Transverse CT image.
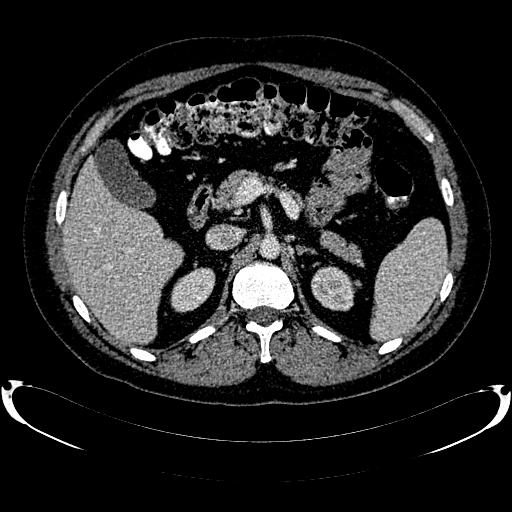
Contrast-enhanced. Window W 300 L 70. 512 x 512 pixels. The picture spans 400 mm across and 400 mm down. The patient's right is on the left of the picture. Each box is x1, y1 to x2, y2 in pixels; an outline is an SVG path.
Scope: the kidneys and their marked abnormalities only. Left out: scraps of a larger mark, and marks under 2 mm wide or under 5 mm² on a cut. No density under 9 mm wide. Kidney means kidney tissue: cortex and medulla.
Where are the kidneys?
The right renal parenchyma is at x1=170 y1=267 x2=217 y2=313, cut through its upper pole. Left kidney tissue: x1=309 y1=266 x2=355 y2=313; the slice crosses its upper pole.
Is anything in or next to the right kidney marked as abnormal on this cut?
No. The right kidney shows no marked focal abnormality here.
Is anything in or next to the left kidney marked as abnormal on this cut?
No. No focal abnormality is marked in the left kidney on this image.